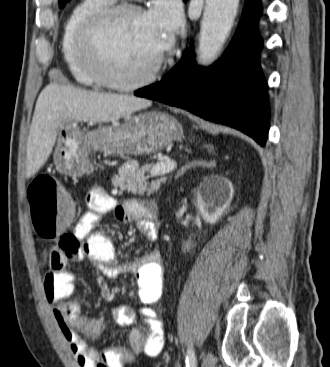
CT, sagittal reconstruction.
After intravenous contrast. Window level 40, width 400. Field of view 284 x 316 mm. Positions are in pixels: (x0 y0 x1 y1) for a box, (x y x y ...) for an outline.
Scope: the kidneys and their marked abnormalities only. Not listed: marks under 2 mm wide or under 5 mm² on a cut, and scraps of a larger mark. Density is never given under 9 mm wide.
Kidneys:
Left kidney tissue: outline (226 178 232 181 235 188 236 197 231 205 231 210 227 211 225 213 223 218 219 223 217 225 209 225 196 212 196 194 194 192 194 188 198 187 198 192 201 198 208 207 207 209 211 212 215 212 216 211 215 208 216 207 221 207 224 205 230 196 230 191 229 187 227 185).
- The left kidney has a focal abnormality of 34 x 29 mm, outline (211 174 222 174 225 176 230 190 230 197 226 204 222 207 217 207 215 209 216 212 210 212 207 210 208 208 198 193 198 185 204 176 209 176); average density 0 HU, close to water in density.